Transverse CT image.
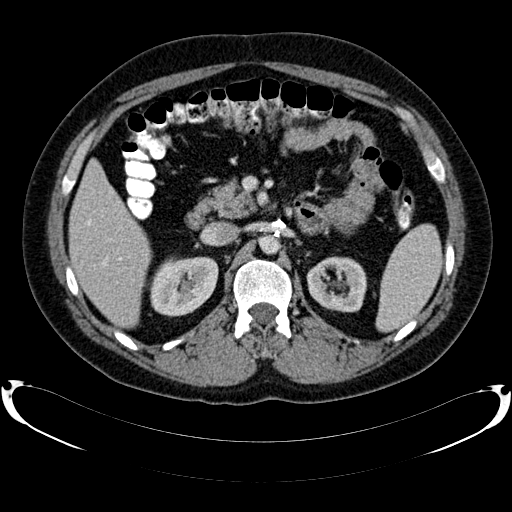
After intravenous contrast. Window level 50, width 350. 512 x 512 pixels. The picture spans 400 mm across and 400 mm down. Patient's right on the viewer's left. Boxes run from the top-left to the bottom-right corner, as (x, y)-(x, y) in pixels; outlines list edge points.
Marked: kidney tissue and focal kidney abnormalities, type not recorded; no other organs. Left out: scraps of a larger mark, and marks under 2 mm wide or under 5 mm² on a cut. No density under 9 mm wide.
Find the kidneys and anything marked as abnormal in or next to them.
The right renal parenchyma is at (149, 255)-(220, 319); the slice crosses its upper third. The left renal parenchyma is at (305, 255)-(368, 314).
No focal lesion is recorded in either kidney on this cut.